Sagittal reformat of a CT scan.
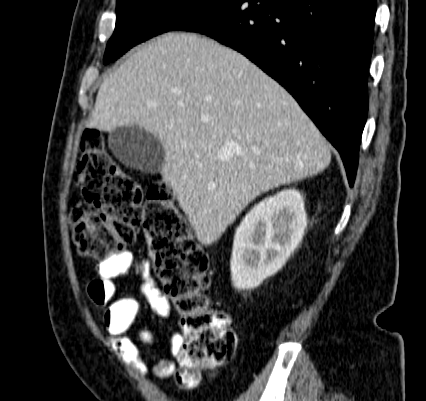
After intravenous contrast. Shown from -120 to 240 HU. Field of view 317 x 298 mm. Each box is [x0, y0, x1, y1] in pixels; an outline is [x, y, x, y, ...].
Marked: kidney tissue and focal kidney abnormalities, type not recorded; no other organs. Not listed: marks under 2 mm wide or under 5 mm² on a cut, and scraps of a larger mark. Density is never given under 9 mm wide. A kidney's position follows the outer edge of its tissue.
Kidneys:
Right kidney tissue: [229, 187, 309, 292].
No focal abnormality is marked in the right kidney on this image.